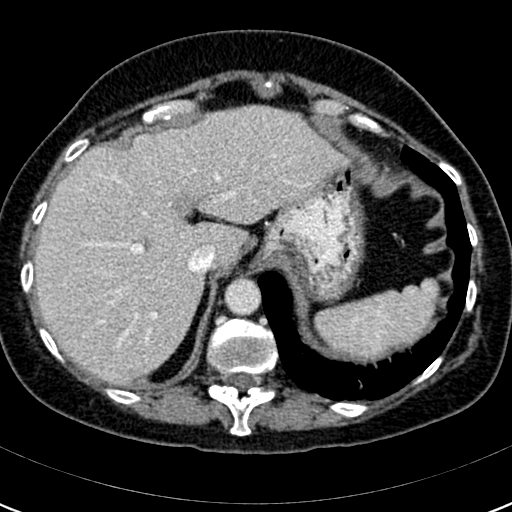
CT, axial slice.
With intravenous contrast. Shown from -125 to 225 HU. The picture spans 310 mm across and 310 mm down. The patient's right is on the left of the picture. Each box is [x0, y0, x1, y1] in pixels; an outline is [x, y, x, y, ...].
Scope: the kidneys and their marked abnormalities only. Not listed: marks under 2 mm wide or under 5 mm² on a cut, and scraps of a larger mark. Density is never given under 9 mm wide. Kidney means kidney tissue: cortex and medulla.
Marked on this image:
This slice is roughly 3 cm above the level of the kidneys and shows no kidney.